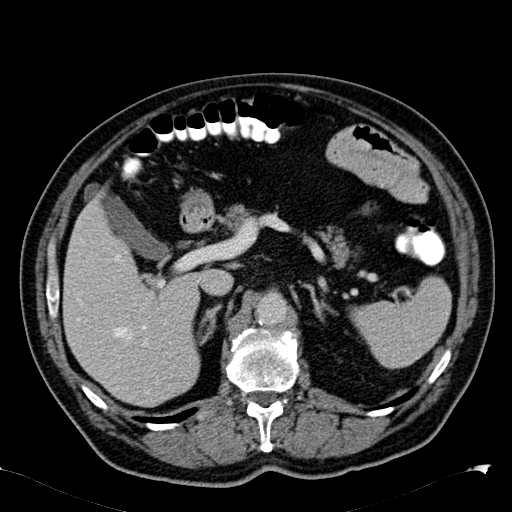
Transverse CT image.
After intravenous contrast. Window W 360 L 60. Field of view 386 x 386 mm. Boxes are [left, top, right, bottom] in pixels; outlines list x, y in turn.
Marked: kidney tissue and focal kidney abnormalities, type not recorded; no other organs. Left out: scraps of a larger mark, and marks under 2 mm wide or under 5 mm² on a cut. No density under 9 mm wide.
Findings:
The slice lies above the level of the kidney, by less than 3 cm; no kidney tissue is cut.